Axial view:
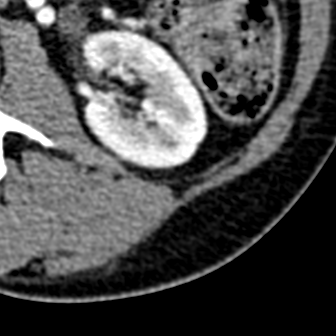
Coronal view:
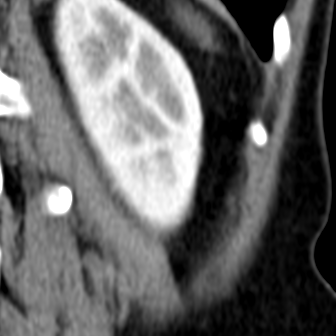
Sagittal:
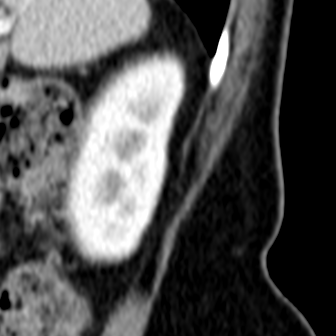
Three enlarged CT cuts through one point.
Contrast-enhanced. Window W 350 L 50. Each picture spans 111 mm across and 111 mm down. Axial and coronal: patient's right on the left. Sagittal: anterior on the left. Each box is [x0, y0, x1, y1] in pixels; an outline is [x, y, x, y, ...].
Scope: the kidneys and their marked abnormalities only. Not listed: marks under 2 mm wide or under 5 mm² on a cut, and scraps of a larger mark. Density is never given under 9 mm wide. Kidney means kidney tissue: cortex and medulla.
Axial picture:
Left kidney [78, 29, 212, 172].
The left kidney shows no marked focal lesion here.
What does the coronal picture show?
Left kidney [52, 0, 206, 236].
The left kidney shows no marked focal lesion here.
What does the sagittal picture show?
The left renal parenchyma is at [61, 49, 190, 265].
The left kidney shows no marked focal lesion here.